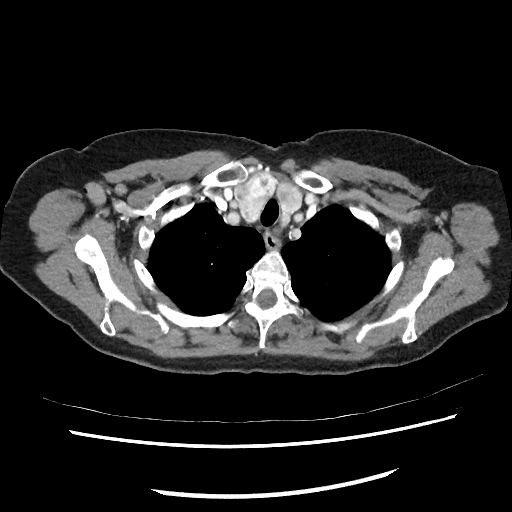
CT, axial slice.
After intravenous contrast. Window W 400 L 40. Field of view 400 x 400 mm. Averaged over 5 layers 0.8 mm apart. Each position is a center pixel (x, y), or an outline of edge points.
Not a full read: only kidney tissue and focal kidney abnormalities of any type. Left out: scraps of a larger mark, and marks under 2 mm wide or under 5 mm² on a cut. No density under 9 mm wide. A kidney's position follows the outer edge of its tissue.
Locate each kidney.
No kidney is on this slice, which lies roughly 21 cm above the level of the kidneys.
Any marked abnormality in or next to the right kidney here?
No.
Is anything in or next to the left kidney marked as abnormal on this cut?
No.